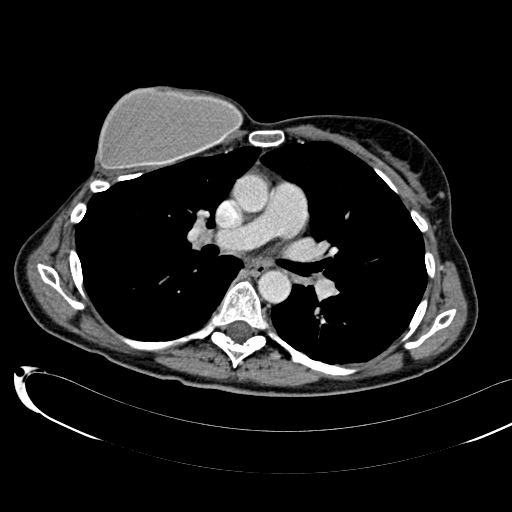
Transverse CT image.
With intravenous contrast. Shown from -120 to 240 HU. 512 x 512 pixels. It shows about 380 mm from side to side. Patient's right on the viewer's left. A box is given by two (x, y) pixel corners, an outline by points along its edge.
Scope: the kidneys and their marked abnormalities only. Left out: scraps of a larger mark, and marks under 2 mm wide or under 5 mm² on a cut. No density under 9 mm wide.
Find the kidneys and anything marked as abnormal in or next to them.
This slice is about 13 cm above the level of the kidneys and shows no kidney.